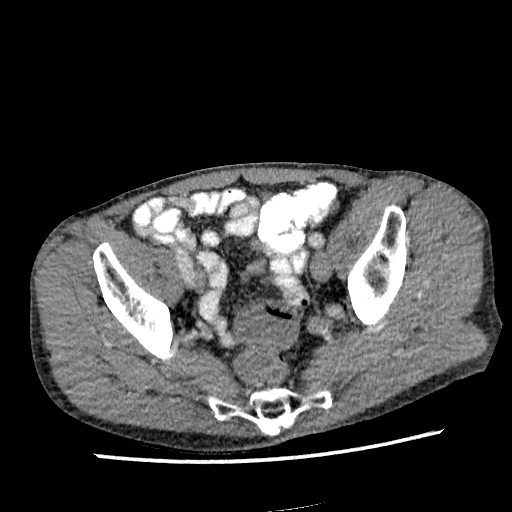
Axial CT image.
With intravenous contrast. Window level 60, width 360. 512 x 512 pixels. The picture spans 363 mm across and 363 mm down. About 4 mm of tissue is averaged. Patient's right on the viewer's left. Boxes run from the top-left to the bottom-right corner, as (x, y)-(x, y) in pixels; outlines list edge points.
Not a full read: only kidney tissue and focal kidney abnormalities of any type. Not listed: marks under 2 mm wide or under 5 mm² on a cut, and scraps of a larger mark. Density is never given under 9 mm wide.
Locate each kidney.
The slice lies below the level of the kidneys, by roughly 10 cm; no kidney tissue is cut.
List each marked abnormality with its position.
None.